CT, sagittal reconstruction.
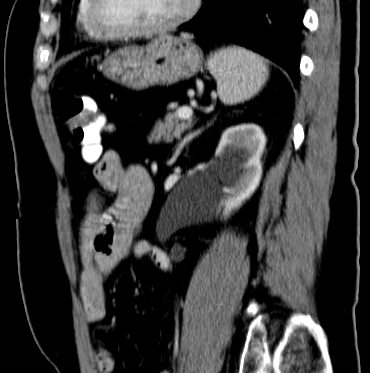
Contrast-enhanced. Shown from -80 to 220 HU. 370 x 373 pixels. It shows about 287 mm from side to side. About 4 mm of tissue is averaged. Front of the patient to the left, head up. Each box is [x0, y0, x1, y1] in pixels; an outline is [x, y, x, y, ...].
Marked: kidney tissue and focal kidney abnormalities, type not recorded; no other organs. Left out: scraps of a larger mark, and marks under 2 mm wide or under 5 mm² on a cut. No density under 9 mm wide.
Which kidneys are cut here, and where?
Left kidney tissue: outline [248, 123, 257, 124, 263, 130, 265, 135, 265, 150, 262, 158, 262, 175, 256, 190, 244, 205, 225, 216, 223, 199, 229, 187, 240, 175, 242, 171, 241, 167, 248, 159, 249, 156, 246, 153, 241, 152, 239, 149, 228, 149, 228, 152, 226, 154, 217, 156, 216, 148, 226, 128, 234, 126, 236, 124].
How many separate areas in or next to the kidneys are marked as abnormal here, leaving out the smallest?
None.
The left kidney shows no marked focal lesion here.